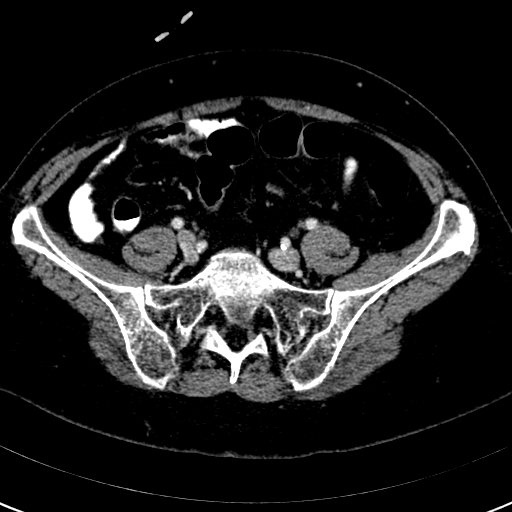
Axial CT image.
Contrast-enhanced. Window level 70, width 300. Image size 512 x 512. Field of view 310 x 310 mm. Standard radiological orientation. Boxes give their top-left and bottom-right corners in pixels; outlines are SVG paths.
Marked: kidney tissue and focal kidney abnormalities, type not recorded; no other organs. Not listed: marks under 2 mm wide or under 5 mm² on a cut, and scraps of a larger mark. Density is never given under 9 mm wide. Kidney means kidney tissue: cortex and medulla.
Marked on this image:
The slice lies below the level of the kidneys, by about 10 cm; no kidney tissue is cut.